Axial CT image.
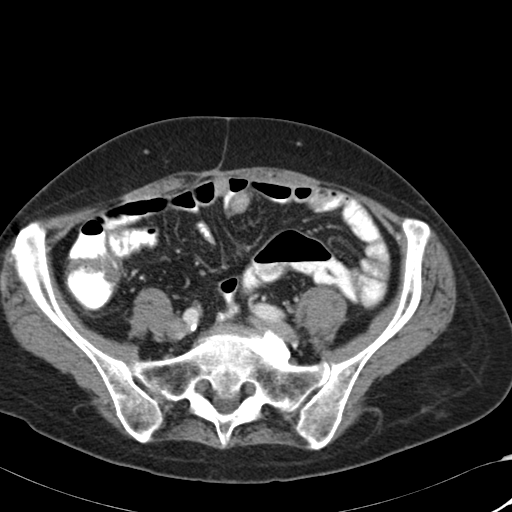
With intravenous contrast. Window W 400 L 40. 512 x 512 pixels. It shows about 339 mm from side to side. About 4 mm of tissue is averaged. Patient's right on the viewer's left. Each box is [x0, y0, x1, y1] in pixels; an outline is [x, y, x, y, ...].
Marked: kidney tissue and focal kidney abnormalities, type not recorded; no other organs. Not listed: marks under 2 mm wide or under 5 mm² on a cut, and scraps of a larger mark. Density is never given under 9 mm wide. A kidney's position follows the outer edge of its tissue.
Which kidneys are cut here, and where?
No kidney is on this slice, which lies about 7 cm below the level of the kidney.
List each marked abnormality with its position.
None.